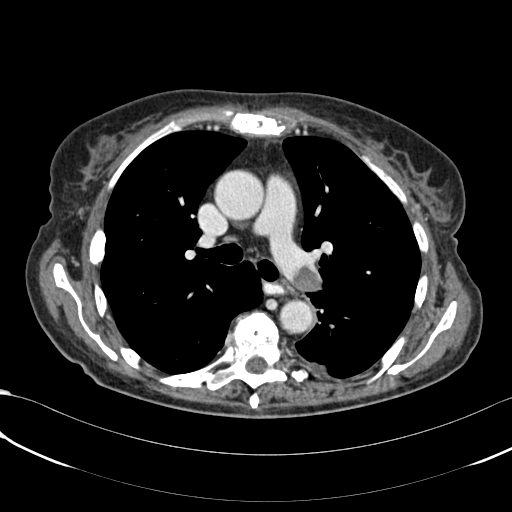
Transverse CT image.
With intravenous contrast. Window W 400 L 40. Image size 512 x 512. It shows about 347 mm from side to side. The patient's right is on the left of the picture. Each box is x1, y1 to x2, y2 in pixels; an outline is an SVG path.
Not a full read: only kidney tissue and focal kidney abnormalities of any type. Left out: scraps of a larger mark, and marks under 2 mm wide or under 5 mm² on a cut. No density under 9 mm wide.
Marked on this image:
The slice lies above the level of the kidneys, by roughly 12 cm; no kidney tissue is cut.